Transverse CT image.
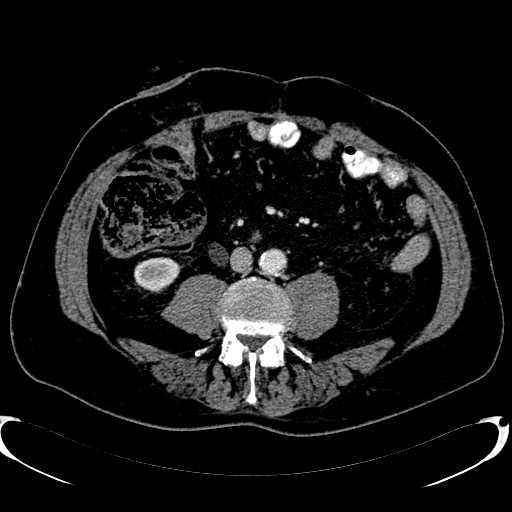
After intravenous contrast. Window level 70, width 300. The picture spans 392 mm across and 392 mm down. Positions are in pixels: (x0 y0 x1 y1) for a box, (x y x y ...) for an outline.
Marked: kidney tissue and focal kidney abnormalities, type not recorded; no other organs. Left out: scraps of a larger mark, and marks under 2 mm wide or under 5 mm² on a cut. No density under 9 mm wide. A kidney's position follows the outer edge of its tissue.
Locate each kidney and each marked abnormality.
Right kidney tissue: outline (159 257 163 257 164 259 171 259 178 263 178 277 175 279 174 282 161 291 144 289 143 287 138 285 136 281 135 270 137 265 143 263 146 260 158 259), cut through its lower third. This cut lies at the very end of the left kidney.
The right kidney shows no marked lesion here.